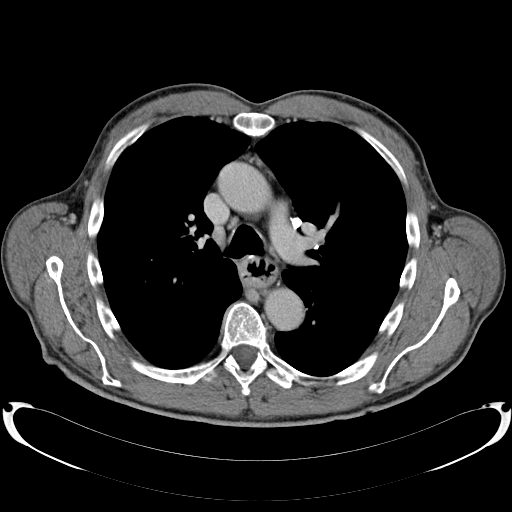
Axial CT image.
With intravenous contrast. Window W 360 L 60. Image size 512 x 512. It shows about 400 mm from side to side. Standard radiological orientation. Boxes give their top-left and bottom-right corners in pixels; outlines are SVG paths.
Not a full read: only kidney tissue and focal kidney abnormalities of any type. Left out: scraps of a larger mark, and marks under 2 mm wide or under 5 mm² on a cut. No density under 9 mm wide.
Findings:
The slice lies above the level of the kidneys, by roughly 12 cm; no kidney tissue is cut.